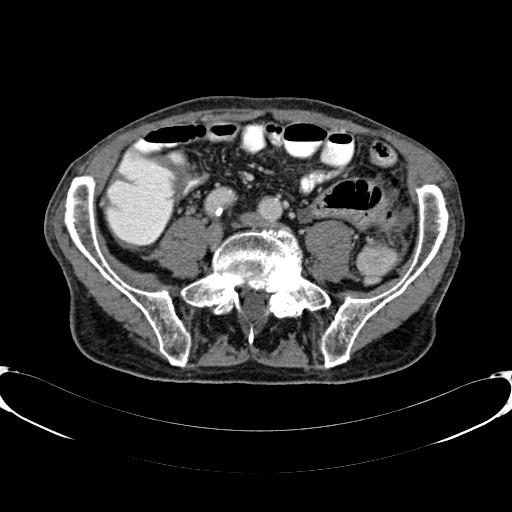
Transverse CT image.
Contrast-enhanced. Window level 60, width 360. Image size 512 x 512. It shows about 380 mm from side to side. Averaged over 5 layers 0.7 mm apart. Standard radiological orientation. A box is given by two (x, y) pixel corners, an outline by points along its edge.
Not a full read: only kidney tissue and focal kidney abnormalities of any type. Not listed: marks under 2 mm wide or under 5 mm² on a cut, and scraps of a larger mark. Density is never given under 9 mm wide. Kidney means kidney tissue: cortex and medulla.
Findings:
This slice is roughly 8 cm below the level of the kidneys and shows no kidney.